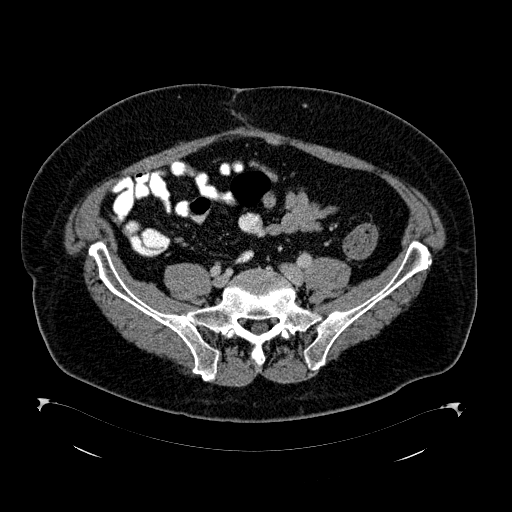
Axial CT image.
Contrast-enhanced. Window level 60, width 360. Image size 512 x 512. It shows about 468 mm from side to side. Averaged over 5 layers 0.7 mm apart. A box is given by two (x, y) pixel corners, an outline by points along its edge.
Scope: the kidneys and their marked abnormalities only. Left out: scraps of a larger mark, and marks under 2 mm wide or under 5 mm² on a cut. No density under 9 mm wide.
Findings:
No kidney is on this slice, which lies roughly 9 cm below the level of the kidneys.